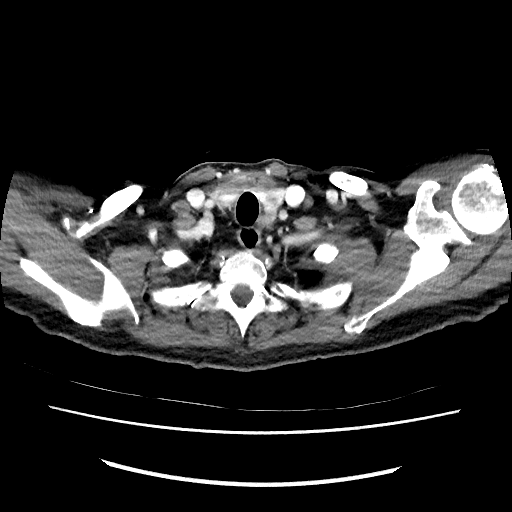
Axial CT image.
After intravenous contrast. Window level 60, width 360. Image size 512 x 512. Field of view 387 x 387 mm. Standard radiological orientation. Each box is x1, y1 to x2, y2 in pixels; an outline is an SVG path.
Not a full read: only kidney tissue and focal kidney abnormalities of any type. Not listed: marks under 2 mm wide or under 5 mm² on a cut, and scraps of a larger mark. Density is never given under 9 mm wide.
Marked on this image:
This slice is roughly 27 cm above the level of the kidney and shows no kidney.